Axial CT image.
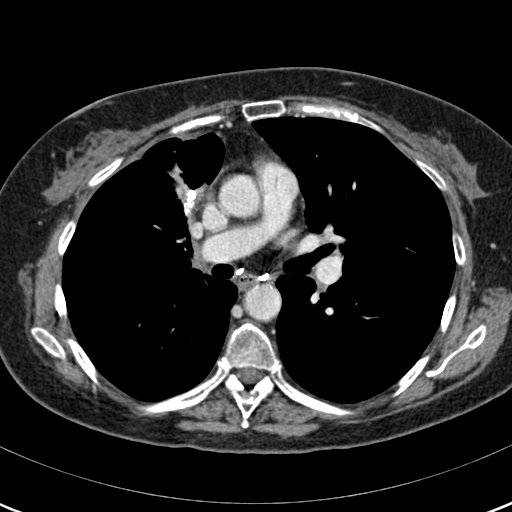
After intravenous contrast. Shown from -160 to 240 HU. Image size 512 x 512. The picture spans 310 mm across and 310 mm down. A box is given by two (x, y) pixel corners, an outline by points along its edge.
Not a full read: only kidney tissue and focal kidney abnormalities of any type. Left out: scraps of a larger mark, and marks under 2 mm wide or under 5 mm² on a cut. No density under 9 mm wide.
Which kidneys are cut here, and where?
This slice is roughly 13 cm above the level of the kidneys and shows no kidney.
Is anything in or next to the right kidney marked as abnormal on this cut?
No.
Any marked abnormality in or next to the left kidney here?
No.